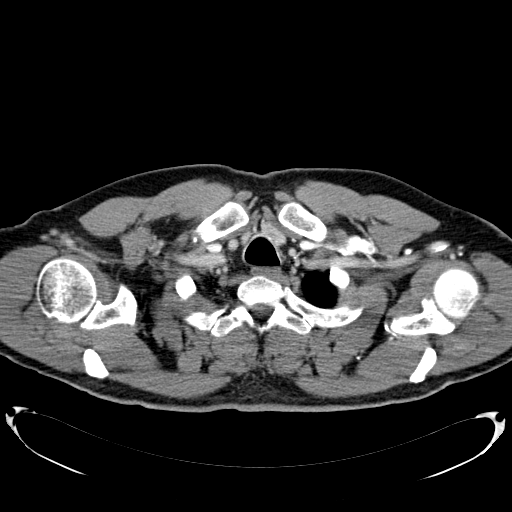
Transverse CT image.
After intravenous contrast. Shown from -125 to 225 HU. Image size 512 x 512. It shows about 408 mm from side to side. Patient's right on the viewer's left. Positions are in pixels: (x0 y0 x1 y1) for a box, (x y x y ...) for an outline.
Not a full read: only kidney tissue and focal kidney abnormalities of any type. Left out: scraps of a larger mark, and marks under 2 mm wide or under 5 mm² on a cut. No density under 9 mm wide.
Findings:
This slice is about 30 cm above the level of the kidneys and shows no kidney.